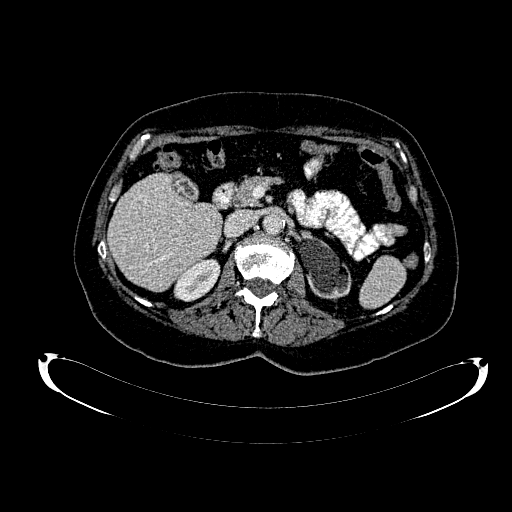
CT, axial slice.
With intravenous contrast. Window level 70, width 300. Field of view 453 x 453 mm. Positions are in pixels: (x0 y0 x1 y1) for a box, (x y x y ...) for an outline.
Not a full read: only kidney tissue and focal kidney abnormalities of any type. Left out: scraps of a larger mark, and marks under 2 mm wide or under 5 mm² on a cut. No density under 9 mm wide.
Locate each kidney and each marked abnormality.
Right kidney tissue: outline (208 260 216 261 220 267 220 275 215 285 208 293 200 297 198 300 183 301 177 298 175 296 174 290 176 284 179 282 183 275 197 264); the slice crosses its upper pole. Left kidney tissue: outline (344 264 348 267 352 280 352 287 347 295 333 299 331 298 321 298 323 296 313 291 308 281 309 275 316 285 323 291 328 292 336 289 341 289 345 285 347 279 347 273 345 270).
No focal lesion is recorded in either kidney on this cut.